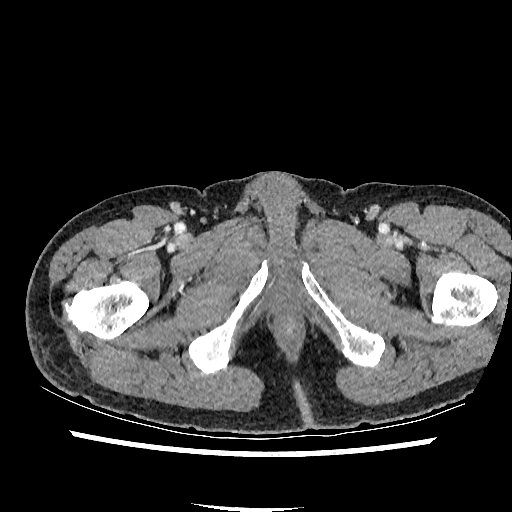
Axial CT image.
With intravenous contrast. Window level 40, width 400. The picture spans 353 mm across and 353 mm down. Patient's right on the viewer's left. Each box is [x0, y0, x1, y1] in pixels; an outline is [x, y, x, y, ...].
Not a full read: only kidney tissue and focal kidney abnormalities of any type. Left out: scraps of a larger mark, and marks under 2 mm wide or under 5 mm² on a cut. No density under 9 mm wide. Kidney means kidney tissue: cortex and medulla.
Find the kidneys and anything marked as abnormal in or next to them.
No kidney is on this slice, which lies about 23 cm below the level of the kidneys.